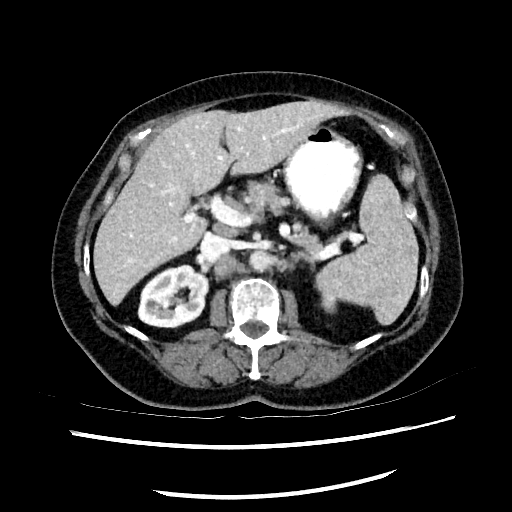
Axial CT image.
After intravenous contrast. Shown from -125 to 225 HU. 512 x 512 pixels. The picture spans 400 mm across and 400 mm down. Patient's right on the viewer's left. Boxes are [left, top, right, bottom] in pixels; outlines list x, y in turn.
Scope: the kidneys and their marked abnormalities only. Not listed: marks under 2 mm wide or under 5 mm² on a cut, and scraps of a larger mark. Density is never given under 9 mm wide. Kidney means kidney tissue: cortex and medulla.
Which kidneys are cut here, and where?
Right kidney tissue: [135, 263, 211, 330]; the slice crosses its middle third. The left renal parenchyma is at [321, 295, 336, 313].
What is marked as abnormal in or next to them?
- The right kidney has a lesion of 7 x 6 mm, lateral part, at [145, 299, 156, 309].
No lesion is recorded in the left kidney on this cut.